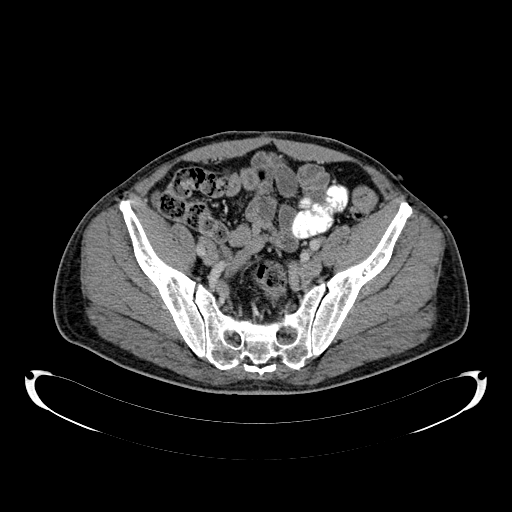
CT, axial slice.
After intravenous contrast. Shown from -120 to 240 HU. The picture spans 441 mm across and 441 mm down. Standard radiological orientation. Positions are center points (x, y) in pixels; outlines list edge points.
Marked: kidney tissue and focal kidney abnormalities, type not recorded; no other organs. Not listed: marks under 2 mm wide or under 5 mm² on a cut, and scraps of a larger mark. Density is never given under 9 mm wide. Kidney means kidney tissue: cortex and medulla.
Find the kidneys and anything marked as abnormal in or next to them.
This slice is about 9 cm below the level of the kidneys and shows no kidney.